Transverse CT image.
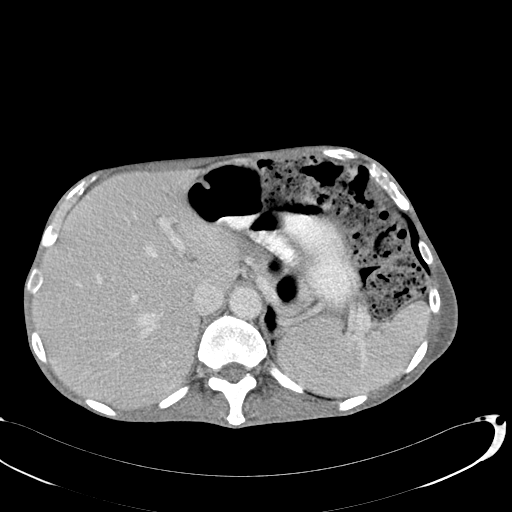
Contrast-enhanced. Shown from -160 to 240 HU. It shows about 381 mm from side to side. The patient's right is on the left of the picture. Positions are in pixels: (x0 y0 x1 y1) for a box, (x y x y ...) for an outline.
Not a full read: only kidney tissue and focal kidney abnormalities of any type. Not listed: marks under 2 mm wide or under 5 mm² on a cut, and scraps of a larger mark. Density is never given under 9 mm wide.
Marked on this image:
No kidney is on this slice, which lies about 5 cm above the level of the kidney.